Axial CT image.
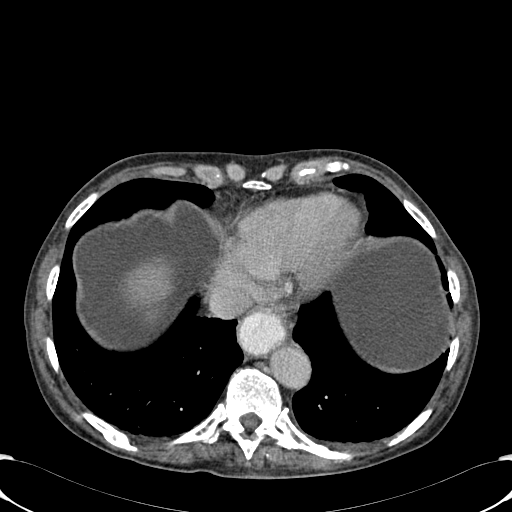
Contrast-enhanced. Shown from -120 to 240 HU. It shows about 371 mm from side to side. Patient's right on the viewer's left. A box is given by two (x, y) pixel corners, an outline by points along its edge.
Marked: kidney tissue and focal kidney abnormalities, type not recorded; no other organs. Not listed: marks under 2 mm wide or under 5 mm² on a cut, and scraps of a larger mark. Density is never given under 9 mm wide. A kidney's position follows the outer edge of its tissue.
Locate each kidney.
No kidney is on this slice, which lies roughly 10 cm above the level of the kidneys.
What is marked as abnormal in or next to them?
None.